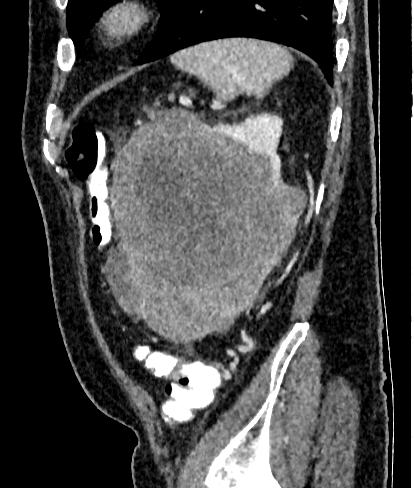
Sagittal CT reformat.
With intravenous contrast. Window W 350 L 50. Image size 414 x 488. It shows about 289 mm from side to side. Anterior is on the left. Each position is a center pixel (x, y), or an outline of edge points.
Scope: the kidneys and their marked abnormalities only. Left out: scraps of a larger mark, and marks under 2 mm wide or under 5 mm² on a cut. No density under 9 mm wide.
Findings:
Left kidney tissue: outline (264, 112) (277, 114) (282, 119) (283, 130) (282, 139) (279, 145) (279, 154) (282, 162) (281, 174) (285, 183) (283, 185) (271, 174) (267, 166) (262, 162) (255, 160) (251, 155) (245, 153) (240, 148) (241, 145) (236, 143) (236, 140) (231, 135) (205, 130) (203, 127) (204, 127) (199, 122) (203, 121) (208, 124) (234, 124) (240, 120) (247, 119) (251, 115) (256, 115).
- 165 mm lesion of the left kidney, outline (173, 107) (181, 107) (183, 109) (186, 109) (190, 113) (195, 114) (196, 119) (202, 125) (204, 125) (205, 129) (218, 133) (233, 135) (237, 142) (242, 144) (240, 148) (247, 153) (253, 155) (256, 160) (262, 161) (267, 165) (271, 173) (275, 176) (278, 181) (284, 185) (299, 189) (307, 197) (306, 208) (302, 213) (300, 221) (292, 236) (289, 252) (268, 277) (264, 284) (263, 289) (259, 293) (261, 301) (252, 304) (243, 313) (240, 314) (230, 327) (225, 331) (218, 331) (206, 334) (200, 339) (195, 339) (187, 343) (173, 343) (168, 341) (166, 337) (157, 333) (135, 314) (131, 314) (128, 311) (126, 311) (119, 304) (106, 276) (106, 264) (108, 257) (110, 253) (116, 249) (117, 244) (121, 240) (117, 236) (115, 214) (114, 208) (112, 206) (113, 168) (117, 157) (118, 149) (124, 143) (134, 138) (137, 135) (136, 131) (142, 128) (146, 128) (149, 122) (160, 120) (164, 113); attenuation near 55 HU, hypodense to the adjacent parenchyma (130 HU).